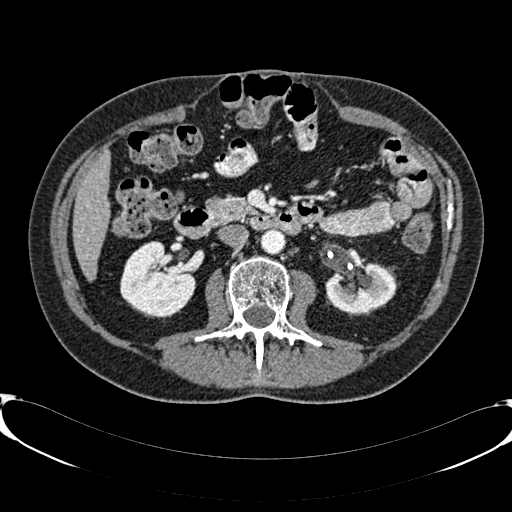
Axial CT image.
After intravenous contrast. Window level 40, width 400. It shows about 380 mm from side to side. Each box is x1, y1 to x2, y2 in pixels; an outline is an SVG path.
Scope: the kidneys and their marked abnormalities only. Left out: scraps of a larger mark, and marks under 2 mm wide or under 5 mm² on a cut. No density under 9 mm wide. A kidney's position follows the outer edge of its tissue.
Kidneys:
Right kidney x1=118 y1=240 x2=197 y2=319, at the level of its mid portion. The left renal parenchyma is at x1=324 y1=261 x2=398 y2=316.
No focal abnormality is marked in either kidney on this image.